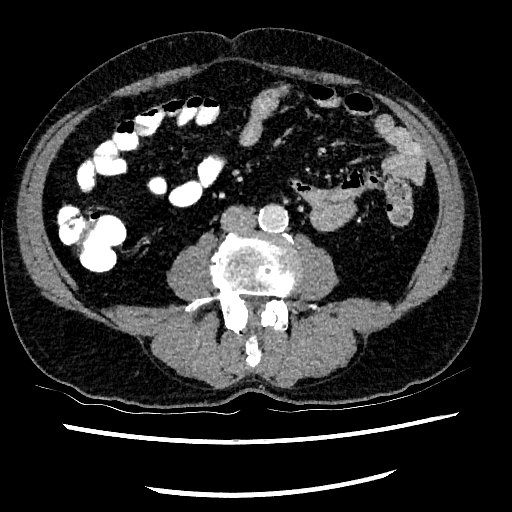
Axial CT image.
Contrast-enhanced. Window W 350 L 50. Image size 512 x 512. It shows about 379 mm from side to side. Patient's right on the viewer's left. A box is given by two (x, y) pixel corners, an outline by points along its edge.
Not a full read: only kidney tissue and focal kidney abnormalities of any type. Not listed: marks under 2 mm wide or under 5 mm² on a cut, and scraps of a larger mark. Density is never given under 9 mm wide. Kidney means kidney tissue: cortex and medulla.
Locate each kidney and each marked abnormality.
No kidney is on this slice, which lies less than 3 cm below the level of the kidneys.